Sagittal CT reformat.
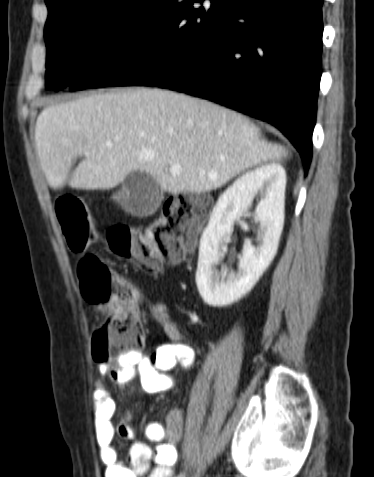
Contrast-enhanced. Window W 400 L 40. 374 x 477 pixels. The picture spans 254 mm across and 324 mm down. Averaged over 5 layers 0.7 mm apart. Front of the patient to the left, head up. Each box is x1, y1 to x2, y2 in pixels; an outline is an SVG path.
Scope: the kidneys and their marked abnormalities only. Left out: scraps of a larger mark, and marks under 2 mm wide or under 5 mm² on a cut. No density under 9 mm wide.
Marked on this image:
Right kidney x1=194 y1=161 x2=288 y2=308.
No lesion is recorded in the right kidney on this cut.